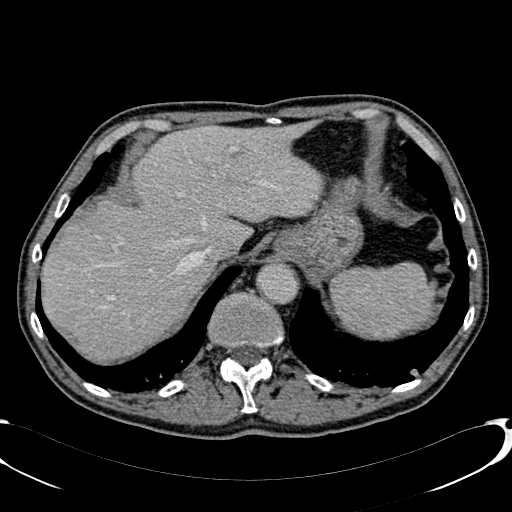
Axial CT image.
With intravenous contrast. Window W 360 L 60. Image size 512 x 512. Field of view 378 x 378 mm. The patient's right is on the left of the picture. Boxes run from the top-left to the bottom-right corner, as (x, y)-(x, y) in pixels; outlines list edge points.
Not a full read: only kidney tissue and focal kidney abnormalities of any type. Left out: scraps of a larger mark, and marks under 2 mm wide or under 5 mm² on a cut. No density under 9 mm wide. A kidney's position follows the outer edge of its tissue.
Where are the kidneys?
The slice lies above the level of the kidneys, by roughly 3 cm; no kidney tissue is cut.
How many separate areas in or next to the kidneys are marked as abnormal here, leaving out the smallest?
None.